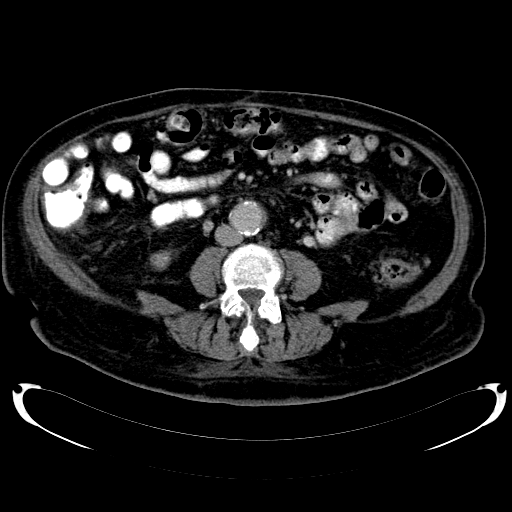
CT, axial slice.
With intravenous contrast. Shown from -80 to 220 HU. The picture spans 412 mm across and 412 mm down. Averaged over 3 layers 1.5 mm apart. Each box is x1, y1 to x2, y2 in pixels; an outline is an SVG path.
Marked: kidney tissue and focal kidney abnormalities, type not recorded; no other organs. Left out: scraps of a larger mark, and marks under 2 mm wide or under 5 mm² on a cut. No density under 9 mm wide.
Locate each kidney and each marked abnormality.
Right kidney tissue: x1=150 y1=248 x2=173 y2=272; the slice crosses its lower third. No left kidney on this image.
No focal abnormality is marked in the right kidney on this image.